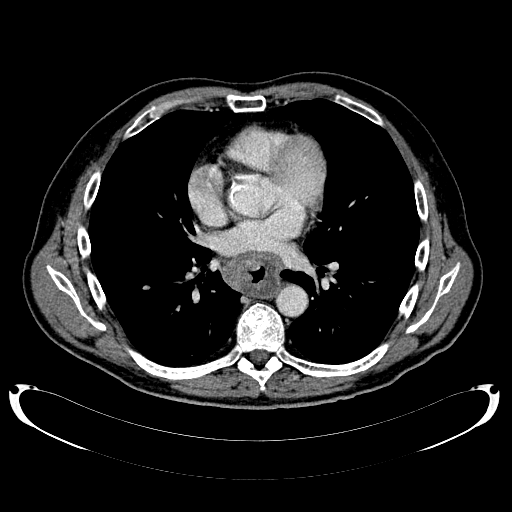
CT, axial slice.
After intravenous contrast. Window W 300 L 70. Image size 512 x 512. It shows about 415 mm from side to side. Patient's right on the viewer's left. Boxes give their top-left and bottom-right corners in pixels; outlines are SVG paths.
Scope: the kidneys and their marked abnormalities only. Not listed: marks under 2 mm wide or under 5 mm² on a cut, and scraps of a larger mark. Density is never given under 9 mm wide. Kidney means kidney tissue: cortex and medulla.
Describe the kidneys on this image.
The slice lies above the level of the kidneys, by roughly 12 cm; no kidney tissue is cut.